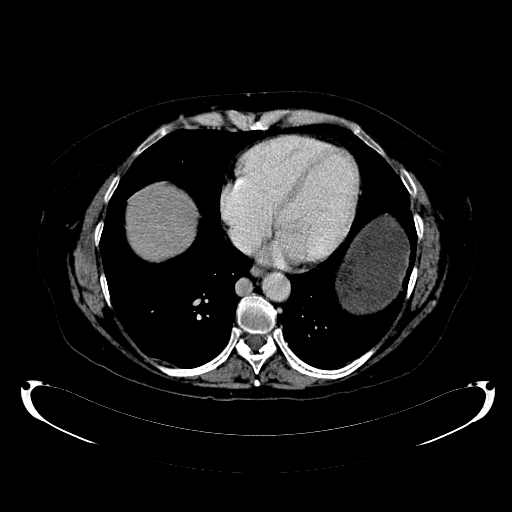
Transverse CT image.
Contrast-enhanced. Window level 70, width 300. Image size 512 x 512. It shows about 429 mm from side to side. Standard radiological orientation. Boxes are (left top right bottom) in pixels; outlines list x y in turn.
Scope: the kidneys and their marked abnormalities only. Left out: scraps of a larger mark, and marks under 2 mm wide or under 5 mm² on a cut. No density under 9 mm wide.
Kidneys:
No kidney is on this slice, which lies about 8 cm above the level of the kidney.